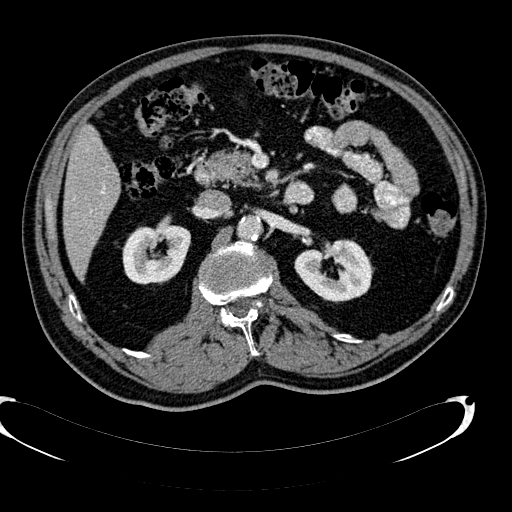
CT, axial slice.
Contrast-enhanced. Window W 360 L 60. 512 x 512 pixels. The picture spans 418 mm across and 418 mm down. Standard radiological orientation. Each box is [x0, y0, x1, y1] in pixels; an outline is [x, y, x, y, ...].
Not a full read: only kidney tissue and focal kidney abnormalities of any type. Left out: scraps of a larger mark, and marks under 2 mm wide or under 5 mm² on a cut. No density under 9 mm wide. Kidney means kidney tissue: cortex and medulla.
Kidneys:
Right kidney tissue: [122, 223, 193, 286]. Left kidney tissue: [293, 238, 374, 303].
No abnormality is recorded in either kidney on this cut.